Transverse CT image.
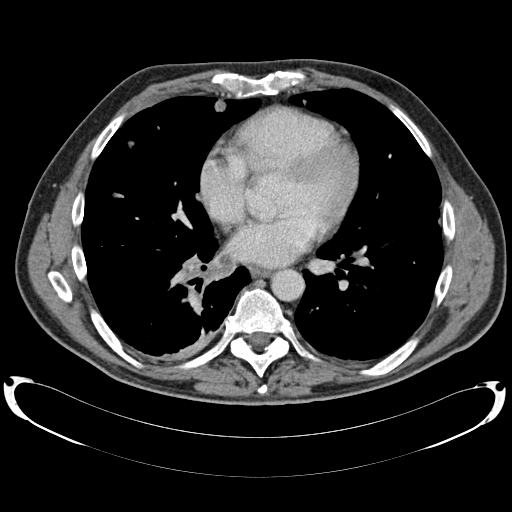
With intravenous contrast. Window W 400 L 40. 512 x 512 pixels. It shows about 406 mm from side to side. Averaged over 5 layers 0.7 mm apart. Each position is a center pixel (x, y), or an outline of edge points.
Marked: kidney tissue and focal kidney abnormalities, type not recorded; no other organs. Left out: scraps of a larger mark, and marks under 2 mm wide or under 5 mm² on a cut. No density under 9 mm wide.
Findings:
No kidney is on this slice, which lies about 11 cm above the level of the kidneys.